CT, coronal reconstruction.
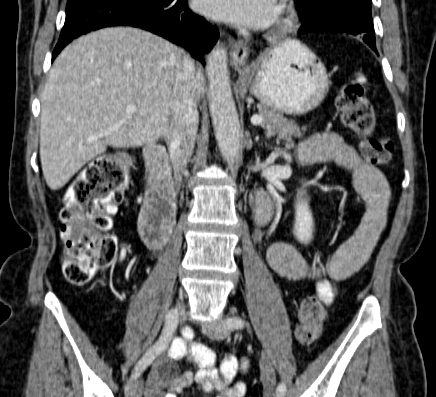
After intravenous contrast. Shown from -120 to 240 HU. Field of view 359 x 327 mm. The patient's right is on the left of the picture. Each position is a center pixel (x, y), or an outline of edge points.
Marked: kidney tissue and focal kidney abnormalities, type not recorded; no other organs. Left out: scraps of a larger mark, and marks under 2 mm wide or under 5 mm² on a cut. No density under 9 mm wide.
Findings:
The right kidney is not seen on this cut. Left kidney tissue: outline (300, 188) (307, 190) (309, 197) (309, 205) (313, 212) (314, 218) (314, 235) (310, 243) (305, 246) (303, 244) (300, 244) (296, 240) (296, 238) (293, 236) (292, 233) (294, 225) (294, 219) (296, 217) (294, 214) (294, 202) (296, 201) (298, 190).
The left kidney shows no marked focal lesion here.